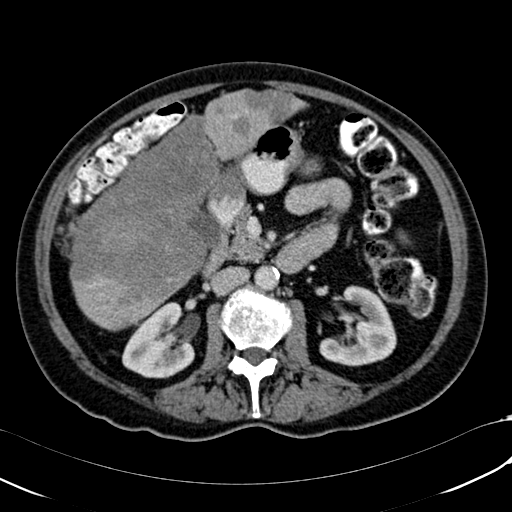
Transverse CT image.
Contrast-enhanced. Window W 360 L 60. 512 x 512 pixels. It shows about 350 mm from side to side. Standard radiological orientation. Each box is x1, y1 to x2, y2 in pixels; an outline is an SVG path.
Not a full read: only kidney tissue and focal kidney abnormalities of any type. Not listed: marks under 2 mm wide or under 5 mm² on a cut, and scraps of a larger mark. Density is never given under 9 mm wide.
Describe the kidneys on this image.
The right renal parenchyma is at x1=120 y1=300 x2=197 y2=380, cut through its mid portion. Left kidney x1=318 y1=285 x2=398 y2=367, at the level of its mid portion.
No focal abnormality is recorded in either kidney on this cut.